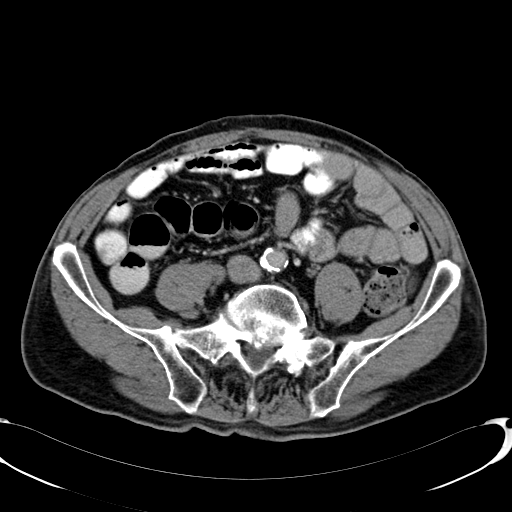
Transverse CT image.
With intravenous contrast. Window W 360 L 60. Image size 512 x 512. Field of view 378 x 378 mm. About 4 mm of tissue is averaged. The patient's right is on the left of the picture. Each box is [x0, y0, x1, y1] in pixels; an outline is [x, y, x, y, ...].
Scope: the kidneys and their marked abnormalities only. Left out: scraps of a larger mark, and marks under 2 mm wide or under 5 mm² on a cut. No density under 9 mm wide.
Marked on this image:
No kidney is on this slice, which lies less than 3 cm below the level of the kidneys.